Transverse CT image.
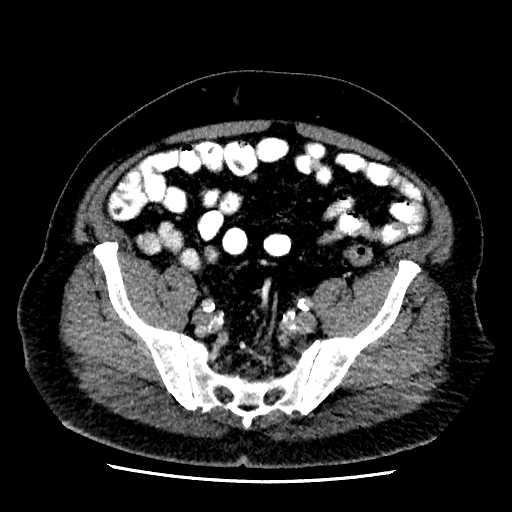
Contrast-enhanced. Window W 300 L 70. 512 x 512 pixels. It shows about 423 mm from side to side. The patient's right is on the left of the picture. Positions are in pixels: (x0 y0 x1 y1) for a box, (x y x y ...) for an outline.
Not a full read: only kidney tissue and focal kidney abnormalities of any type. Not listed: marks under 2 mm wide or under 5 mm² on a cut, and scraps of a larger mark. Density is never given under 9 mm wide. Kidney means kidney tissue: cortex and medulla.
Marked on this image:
This slice is about 6 cm below the level of the kidneys and shows no kidney.